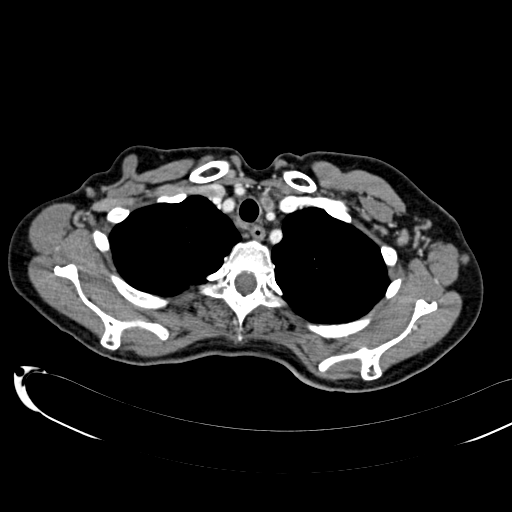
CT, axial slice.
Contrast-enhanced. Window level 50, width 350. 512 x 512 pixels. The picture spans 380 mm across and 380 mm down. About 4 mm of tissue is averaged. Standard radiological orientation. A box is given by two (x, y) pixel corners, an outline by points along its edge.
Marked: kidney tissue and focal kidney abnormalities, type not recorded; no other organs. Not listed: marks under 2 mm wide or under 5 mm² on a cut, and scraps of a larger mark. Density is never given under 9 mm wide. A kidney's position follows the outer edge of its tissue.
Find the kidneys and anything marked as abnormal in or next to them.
The slice lies above the level of the kidneys, by roughly 21 cm; no kidney tissue is cut.